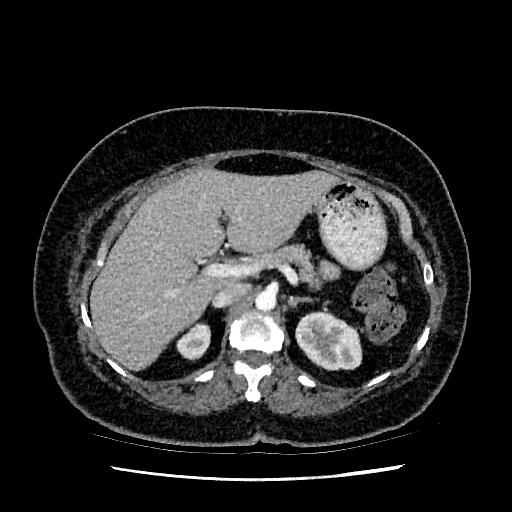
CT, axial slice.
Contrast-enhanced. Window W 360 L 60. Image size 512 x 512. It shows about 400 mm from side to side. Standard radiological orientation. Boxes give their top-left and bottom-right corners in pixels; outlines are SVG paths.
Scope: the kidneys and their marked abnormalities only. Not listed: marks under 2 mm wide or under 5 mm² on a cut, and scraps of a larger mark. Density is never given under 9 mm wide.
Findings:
Right kidney tissue: outline M198 324H205L209 326L210 329L209 347L207 348L204 355L194 358L193 360H189L188 358L184 357L178 351L177 342L193 326Z, at the level of its upper third. Left kidney tissue: outline M314 312H324L325 314L332 315L336 319L342 320L349 326H352L354 329H356L358 337L360 338L362 358L361 364L355 369H324L323 367L315 364L313 361L310 360L305 352L298 346L296 339V329L298 323L300 322L302 317L313 314Z, cut through its upper third.
No abnormality is recorded in either kidney on this cut.